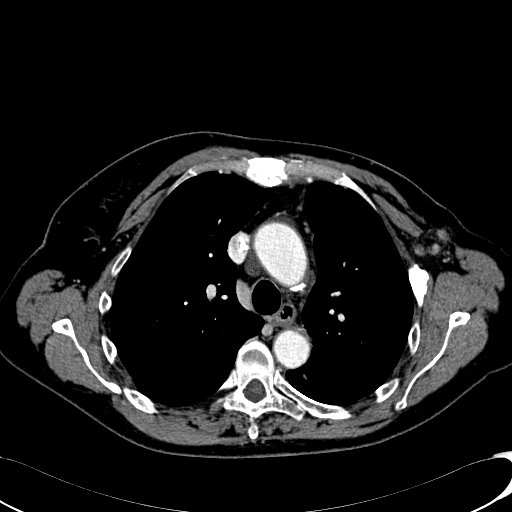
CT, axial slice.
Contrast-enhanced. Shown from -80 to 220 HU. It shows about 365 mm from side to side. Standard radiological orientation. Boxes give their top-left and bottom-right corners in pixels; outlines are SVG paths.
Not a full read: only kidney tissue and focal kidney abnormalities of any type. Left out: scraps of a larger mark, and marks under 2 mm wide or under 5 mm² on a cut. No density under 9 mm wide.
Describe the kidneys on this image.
The slice lies above the level of the kidneys, by roughly 15 cm; no kidney tissue is cut.